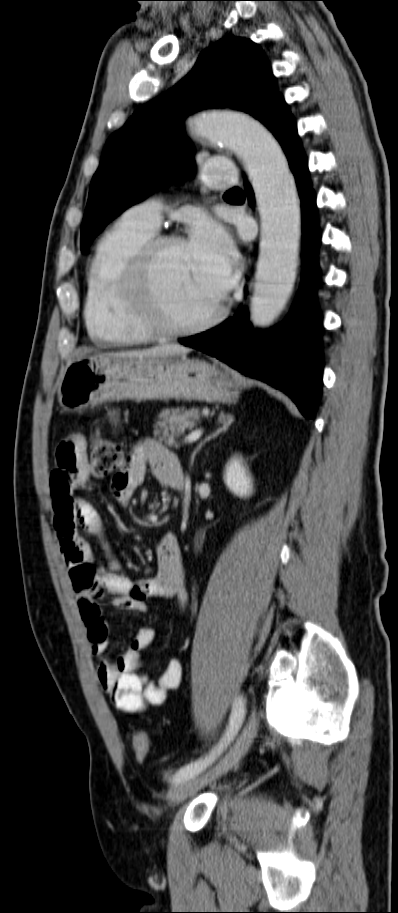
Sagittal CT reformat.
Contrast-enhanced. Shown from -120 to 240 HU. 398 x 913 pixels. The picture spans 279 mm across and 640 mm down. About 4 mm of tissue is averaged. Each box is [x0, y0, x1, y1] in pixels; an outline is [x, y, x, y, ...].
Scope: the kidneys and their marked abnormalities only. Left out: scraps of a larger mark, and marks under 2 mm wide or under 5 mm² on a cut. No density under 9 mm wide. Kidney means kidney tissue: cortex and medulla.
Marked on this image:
The left renal parenchyma is at [222, 456, 253, 498].
No focal abnormality is marked in the left kidney on this image.